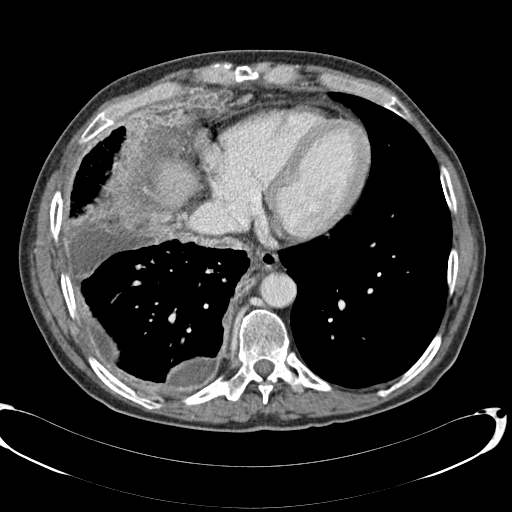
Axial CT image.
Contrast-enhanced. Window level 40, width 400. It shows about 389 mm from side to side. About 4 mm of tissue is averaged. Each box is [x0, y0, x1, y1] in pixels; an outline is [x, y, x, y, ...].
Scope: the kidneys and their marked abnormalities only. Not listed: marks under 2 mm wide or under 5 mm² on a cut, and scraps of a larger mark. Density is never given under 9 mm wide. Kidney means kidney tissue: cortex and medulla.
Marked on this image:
No kidney is on this slice, which lies about 7 cm above the level of the kidney.